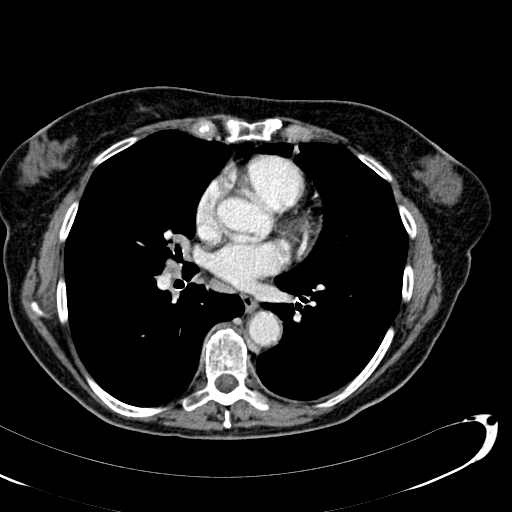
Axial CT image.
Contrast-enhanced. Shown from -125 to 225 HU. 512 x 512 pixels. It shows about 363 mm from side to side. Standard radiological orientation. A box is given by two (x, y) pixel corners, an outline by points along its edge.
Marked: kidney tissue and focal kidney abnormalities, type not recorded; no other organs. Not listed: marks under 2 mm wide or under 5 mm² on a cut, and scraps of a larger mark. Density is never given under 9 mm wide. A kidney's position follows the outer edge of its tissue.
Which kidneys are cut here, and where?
This slice is about 11 cm above the level of the kidneys and shows no kidney.
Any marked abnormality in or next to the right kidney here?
No.
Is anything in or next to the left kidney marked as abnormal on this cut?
No.